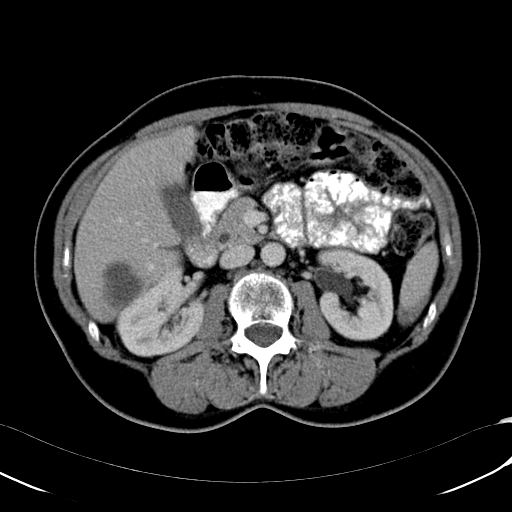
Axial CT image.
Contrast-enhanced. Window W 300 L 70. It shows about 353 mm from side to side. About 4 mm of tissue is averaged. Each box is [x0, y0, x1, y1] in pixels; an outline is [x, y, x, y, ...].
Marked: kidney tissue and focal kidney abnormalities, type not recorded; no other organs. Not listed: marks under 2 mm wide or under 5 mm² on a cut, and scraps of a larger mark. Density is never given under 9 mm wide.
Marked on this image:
The right renal parenchyma is at [116, 267, 206, 358], cut through its interpolar region. Left kidney tissue: [317, 248, 395, 342], at the level of its interpolar region.
No focal abnormality is marked in either kidney on this image.